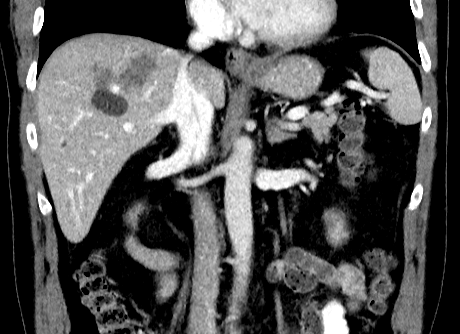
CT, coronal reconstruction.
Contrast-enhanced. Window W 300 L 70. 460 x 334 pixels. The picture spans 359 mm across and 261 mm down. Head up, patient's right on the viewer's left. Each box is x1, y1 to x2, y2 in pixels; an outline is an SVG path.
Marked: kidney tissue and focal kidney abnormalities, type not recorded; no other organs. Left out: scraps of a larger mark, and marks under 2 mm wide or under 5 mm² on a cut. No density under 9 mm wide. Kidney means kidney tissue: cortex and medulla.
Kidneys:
No right kidney on this image. Left kidney tissue: x1=323 y1=209 x2=350 y2=248.
The left kidney shows no marked abnormality here.